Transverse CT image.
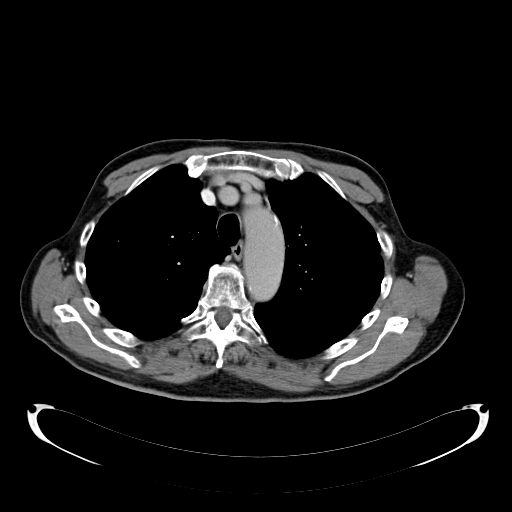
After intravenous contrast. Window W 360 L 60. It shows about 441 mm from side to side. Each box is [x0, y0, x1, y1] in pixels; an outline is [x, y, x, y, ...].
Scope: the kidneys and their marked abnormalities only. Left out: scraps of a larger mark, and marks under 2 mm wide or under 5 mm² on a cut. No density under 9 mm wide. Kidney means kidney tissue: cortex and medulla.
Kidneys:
The slice lies above the level of the kidneys, by roughly 19 cm; no kidney tissue is cut.